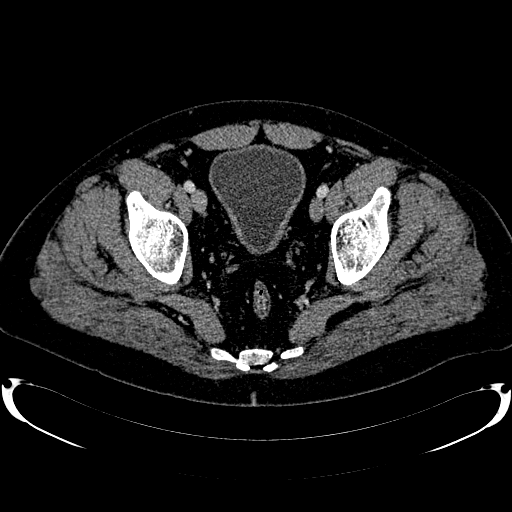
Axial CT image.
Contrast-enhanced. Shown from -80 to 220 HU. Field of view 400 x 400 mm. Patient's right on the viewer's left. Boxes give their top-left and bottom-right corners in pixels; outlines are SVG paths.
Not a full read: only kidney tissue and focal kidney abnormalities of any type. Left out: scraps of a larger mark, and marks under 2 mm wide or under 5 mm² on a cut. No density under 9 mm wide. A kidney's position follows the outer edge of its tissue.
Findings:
No kidney is on this slice, which lies about 16 cm below the level of the kidneys.